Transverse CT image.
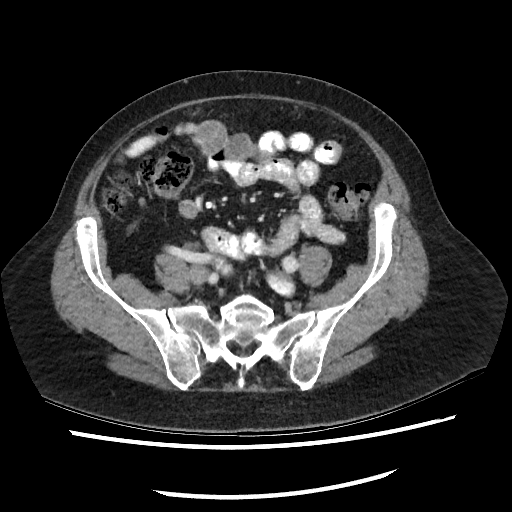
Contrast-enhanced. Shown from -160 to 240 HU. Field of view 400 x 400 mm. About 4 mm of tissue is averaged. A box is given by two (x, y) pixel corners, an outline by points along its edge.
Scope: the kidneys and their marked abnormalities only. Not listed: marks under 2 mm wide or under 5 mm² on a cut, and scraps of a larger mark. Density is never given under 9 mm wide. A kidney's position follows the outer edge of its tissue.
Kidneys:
The slice lies below the level of the kidneys, by roughly 4 cm; no kidney tissue is cut.